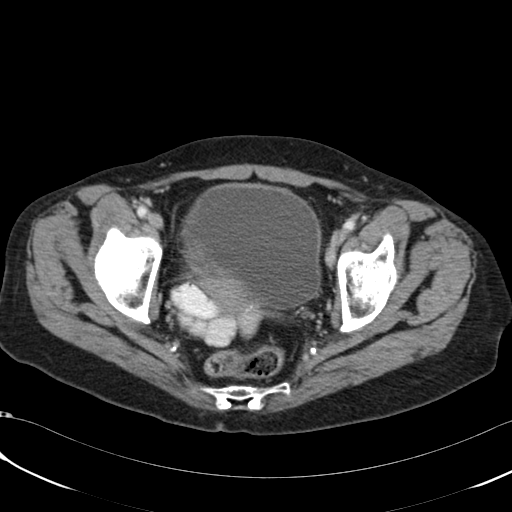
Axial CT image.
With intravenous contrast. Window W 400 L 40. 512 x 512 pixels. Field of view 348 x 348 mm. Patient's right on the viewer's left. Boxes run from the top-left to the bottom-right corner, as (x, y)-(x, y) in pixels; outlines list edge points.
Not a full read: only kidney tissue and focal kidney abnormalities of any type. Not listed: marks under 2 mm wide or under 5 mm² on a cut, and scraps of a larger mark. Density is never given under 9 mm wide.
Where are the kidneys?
This slice is roughly 13 cm below the level of the kidneys and shows no kidney.
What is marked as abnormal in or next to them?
None.